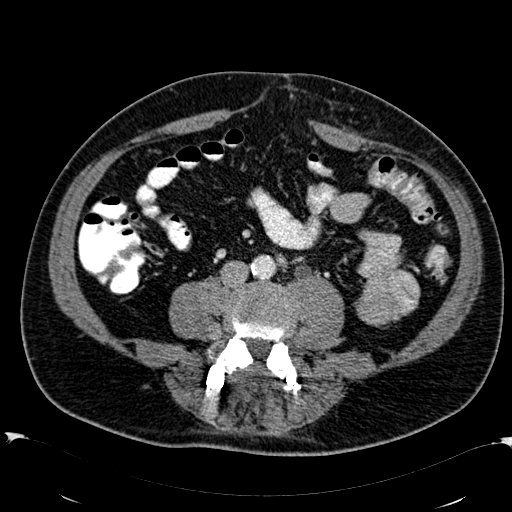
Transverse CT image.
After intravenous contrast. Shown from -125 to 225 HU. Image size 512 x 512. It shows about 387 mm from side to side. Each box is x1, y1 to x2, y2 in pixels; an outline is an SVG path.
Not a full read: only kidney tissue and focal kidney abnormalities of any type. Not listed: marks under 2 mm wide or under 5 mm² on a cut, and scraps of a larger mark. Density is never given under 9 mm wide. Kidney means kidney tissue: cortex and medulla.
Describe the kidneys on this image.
This slice is less than 3 cm below the level of the kidneys and shows no kidney.